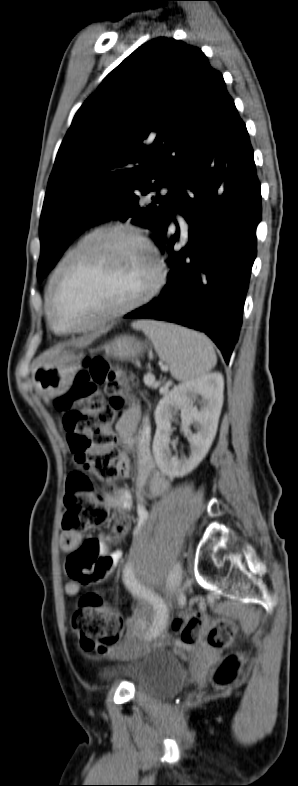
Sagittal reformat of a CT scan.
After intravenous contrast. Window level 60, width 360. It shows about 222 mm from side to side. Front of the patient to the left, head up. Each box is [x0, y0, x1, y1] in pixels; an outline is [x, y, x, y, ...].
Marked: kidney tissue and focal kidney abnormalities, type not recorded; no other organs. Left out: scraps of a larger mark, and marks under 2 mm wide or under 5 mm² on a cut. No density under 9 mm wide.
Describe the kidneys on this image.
Left kidney [150, 370, 226, 481].
No focal abnormality is marked in the left kidney on this image.